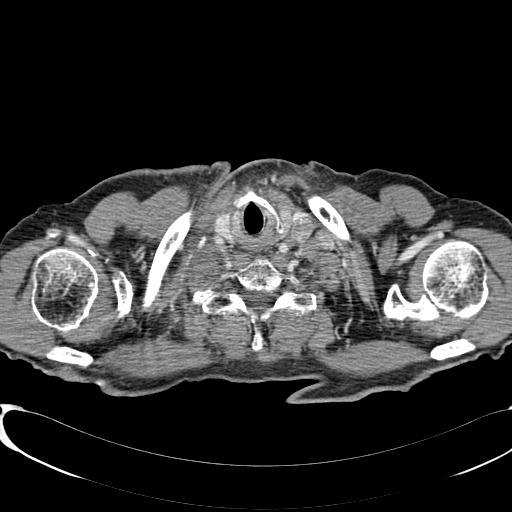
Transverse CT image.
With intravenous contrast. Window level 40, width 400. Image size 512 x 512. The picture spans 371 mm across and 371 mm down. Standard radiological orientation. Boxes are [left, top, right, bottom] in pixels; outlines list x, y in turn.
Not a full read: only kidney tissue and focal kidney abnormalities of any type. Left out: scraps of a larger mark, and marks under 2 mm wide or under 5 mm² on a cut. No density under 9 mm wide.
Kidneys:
No kidney is on this slice, which lies roughly 25 cm above the level of the kidneys.